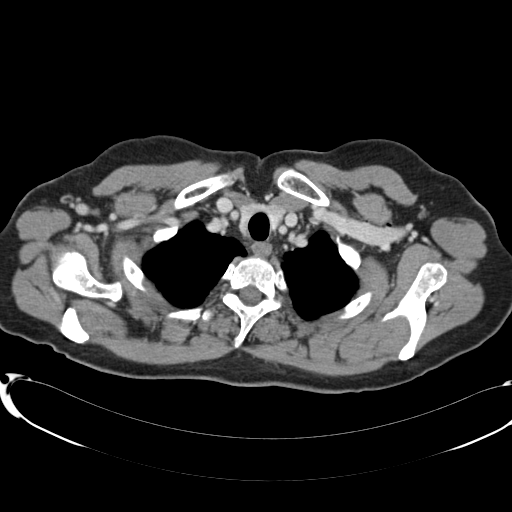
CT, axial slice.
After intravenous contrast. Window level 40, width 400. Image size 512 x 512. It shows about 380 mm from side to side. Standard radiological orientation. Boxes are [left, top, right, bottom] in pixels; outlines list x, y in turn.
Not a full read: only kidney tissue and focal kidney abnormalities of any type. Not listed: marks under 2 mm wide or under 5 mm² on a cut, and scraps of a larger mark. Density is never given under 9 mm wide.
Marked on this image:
The slice lies above the level of the kidneys, by about 27 cm; no kidney tissue is cut.